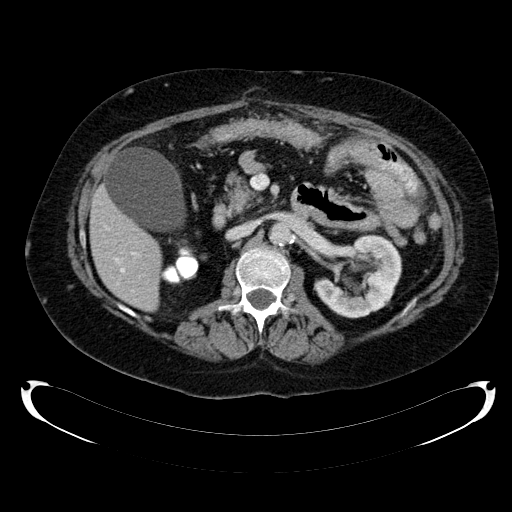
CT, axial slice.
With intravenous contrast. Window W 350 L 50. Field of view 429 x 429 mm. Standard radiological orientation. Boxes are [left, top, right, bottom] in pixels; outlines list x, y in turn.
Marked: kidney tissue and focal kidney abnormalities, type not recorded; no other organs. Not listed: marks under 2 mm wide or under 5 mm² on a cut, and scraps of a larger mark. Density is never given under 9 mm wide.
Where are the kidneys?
The right renal fossa holds no kidney. Left kidney tissue: outline [371, 235, 381, 236, 382, 238, 390, 241, 393, 243, 396, 250, 399, 252, 401, 258, 401, 274, 399, 282, 395, 286, 393, 296, 390, 298, 389, 301, 385, 303, 384, 307, 380, 310, 373, 311, 369, 315, 361, 316, 358, 318, 350, 318, 339, 315, 329, 308, 324, 302, 322, 302, 319, 296, 317, 295, 315, 290, 316, 280, 327, 278, 331, 280, 347, 296, 363, 297, 366, 292, 368, 292, 370, 289, 370, 274, 378, 268, 380, 262, 369, 253, 366, 255, 358, 254, 357, 250, 353, 246, 354, 241, 361, 238, 362, 236]; the slice crosses its mid portion.
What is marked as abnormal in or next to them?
Area marked in the left renal sinus, outline [353, 263, 360, 263, 362, 265, 362, 270, 358, 271, 352, 277, 352, 278, 356, 285, 356, 290, 355, 292, 350, 292, 344, 283, 340, 280, 339, 276, 344, 269, 346, 269]; lesion or part of the collecting system, not told apart; mean about -10 HU, hypodense to the adjacent parenchyma (80 HU).
8 x 5 mm focal lesion of the left kidney, posterolateral part, at [383, 298, 392, 307].